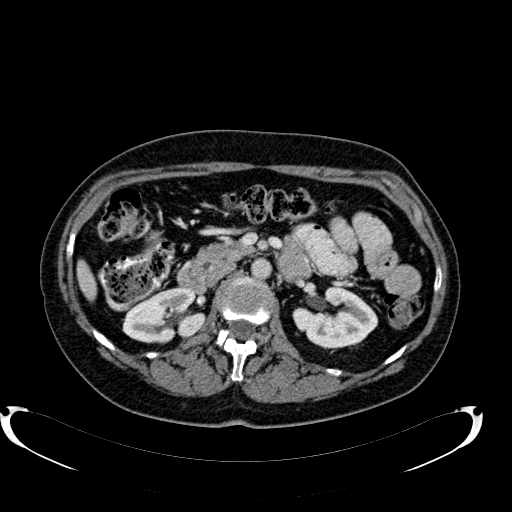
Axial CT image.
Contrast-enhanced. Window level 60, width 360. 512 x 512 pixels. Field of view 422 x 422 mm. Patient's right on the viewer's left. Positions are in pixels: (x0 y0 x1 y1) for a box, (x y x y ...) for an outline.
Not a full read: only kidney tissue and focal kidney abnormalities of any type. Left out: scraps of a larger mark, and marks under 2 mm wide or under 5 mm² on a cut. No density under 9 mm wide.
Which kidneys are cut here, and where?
Right kidney tissue: in two parts, outline (172 289 186 289 193 291 195 297 194 301 184 311 171 312 169 308 166 310 163 318 164 324 160 328 169 328 175 330 175 335 173 336 171 341 161 343 137 341 127 336 124 331 123 332 123 324 125 322 126 315 133 307 140 305 142 302 159 294 160 292) and outline (198 313 204 314 204 322 201 325 200 329 195 334 187 337 183 337 178 334 178 326 180 325 180 320 182 318 186 317 187 315 192 315). Left kidney (292 285 380 350), at the level of its middle third.
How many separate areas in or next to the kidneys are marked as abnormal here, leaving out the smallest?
None.
No lesion is recorded in either kidney on this cut.